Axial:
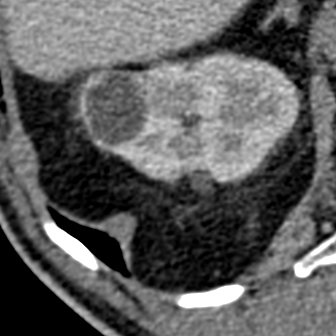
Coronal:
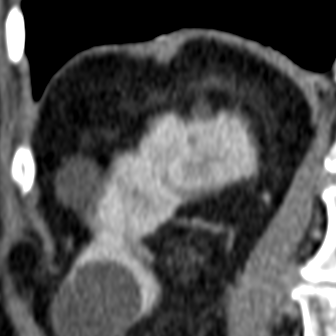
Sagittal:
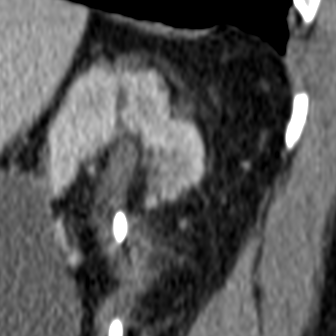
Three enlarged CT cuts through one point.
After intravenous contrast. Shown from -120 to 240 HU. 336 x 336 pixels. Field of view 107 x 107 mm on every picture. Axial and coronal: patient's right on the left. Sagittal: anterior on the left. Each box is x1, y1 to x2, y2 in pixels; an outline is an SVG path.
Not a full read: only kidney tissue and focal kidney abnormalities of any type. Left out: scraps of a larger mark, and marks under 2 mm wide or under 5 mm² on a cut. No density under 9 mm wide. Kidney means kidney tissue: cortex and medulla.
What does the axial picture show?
Right kidney tissue: outline M204 52H241L261 62H269L275 65L286 76H289L290 80L298 88L300 95V119L295 124V129L276 156V159L262 163V167L249 178L242 179L228 186L226 184H218L211 174L205 170H190L189 168L186 173L167 181H158L150 178L122 162H117L112 159L109 154L101 151L85 135L81 123L71 110V93L74 87L85 76H90L106 68L108 73L87 94V114L92 122L95 133L102 140L110 143L127 141L134 138L144 128L146 123V93L129 71L150 70L158 65H166L177 60H189L196 54H202Z.
| Finding and side | Description | Size on this cut | Attenuation | Position |
|---|---|---|---|---|
| abnormality, right kidney | lateral part | 2.3 x 2.0 cm | attenuation near 5 HU, near water density | outline M107 73H129L146 92V124L144 129L135 138L122 143H109L101 140L95 134L92 123L87 115V93Z |
| abnormality, right kidney | posterior part | 1.1 x 0.7 cm | - | outline M193 170H206L211 173L214 177V196L213 197H206L199 192H196L193 189L192 185L190 183V171Z |
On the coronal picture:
Right kidney tissue: outline M229 107L235 108L239 119L247 131V135L254 144V174L245 180L231 181L220 190L204 191L194 195L163 222L155 237H146L142 240L143 245L151 253L149 259L150 273L158 297L139 324L133 327L131 325L141 305L143 296L128 269L116 261H86L81 265H74V257L96 235L86 226L99 211L98 200L103 192L108 174L122 167L123 165L118 159L133 154V143L147 130L150 121L158 116L165 115L172 120H179L188 124H199L218 111Z.
| Finding and side | Description | Size on this cut | Attenuation | Position |
|---|---|---|---|---|
| abnormality, right kidney | partly outside the picture | - | - | outline M84 261H118L129 269L140 288L143 294L141 306L126 335H58L52 329L50 324L54 295L73 277L75 267Z |
| abnormality, right kidney | lateral part | 2.0 x 1.6 cm | - | outline M76 154H84L95 161L106 178L103 194L97 205L99 212L95 214L87 215L76 210L66 209L62 205L53 183L62 163Z |
| abnormality, right kidney | - | - | - | x1=189 y1=103 x2=215 y2=117 |
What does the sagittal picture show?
Right kidney tissue: outline M115 57L143 59L159 69L165 79V93L168 98L170 111L182 122L190 124L195 128L201 137L203 144L202 175L193 181L175 199L165 204L159 202L161 199V194L157 185L152 155L144 143L142 135L134 121L127 115H122L118 119L109 145L83 171L75 172L58 191H51L39 185L31 176L32 171H39L44 165L43 153L54 111L59 103L67 98L76 78L93 59Z.
| Finding and side | Description | Size on this cut | Attenuation | Position |
|---|---|---|---|---|
| abnormality, right kidney | partly outside the picture | - | - | outline M0 171H15L33 176L41 185L53 192L47 206L51 210V222L58 245L70 266L81 308L76 335H0Z |
| abnormality, right kidney | posterior part | - | - | x1=168 y1=103 x2=198 y2=117 |
The abnormality at x1=188 y1=168 x2=216 y2=199 (axial), x1=189 y1=103 x2=215 y2=117 (coronal) and x1=168 y1=103 x2=198 y2=117 (sagittal) is one and the same: right kidney, axial size 1.1 x 0.7 cm.